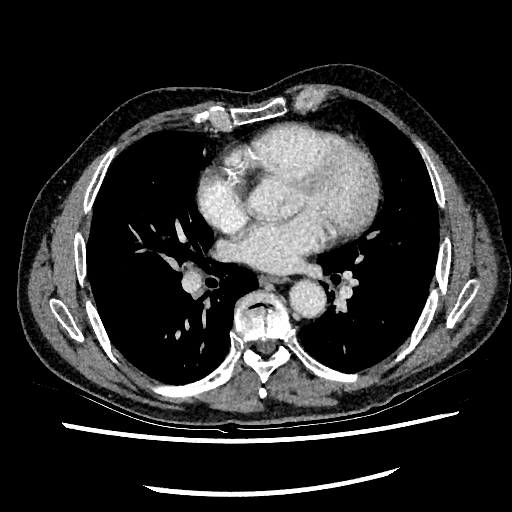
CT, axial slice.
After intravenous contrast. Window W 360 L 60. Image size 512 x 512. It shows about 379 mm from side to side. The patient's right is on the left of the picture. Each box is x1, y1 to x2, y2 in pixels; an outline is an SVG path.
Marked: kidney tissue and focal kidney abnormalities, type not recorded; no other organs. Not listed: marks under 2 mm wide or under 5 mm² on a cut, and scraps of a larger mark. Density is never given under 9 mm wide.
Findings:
No kidney is on this slice, which lies about 13 cm above the level of the kidneys.